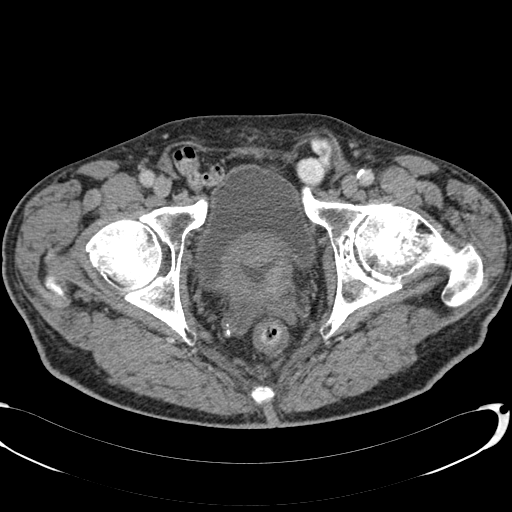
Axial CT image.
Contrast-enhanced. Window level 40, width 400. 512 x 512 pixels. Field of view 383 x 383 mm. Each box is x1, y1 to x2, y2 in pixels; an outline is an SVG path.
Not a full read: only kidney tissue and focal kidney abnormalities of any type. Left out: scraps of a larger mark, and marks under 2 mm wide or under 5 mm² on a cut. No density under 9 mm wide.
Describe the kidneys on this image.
The slice lies below the level of the kidneys, by about 11 cm; no kidney tissue is cut.